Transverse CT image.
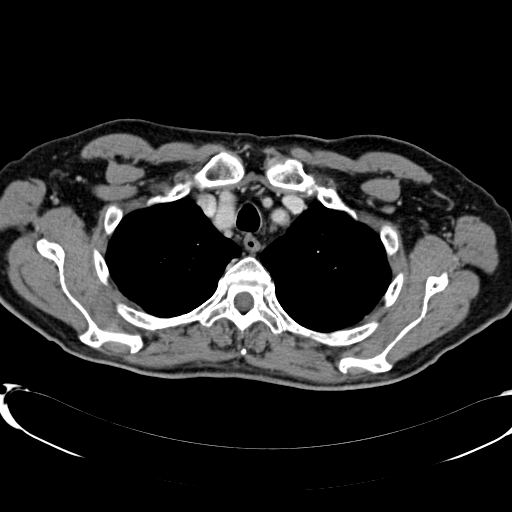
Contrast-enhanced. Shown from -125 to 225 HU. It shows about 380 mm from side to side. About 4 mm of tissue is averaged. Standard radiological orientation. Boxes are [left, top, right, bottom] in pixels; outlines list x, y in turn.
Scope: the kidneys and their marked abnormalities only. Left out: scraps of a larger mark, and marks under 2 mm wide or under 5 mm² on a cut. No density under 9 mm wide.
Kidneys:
No kidney is on this slice, which lies roughly 27 cm above the level of the kidney.